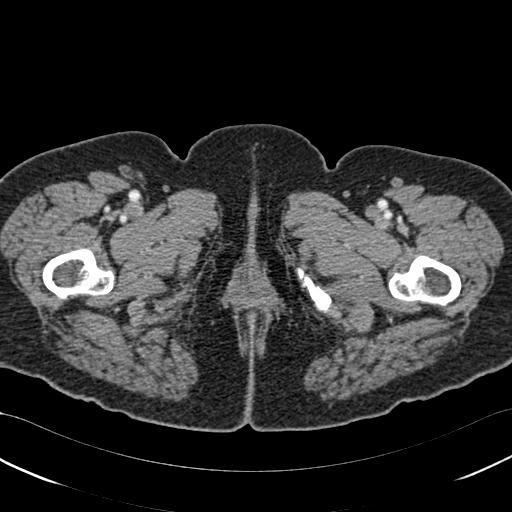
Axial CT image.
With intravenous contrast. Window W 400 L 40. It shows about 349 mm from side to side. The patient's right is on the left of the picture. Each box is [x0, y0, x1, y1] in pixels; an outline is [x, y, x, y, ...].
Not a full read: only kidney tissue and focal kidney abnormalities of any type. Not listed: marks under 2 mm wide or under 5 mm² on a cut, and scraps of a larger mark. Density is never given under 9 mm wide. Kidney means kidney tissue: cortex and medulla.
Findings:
The slice lies below the level of the kidneys, by roughly 22 cm; no kidney tissue is cut.